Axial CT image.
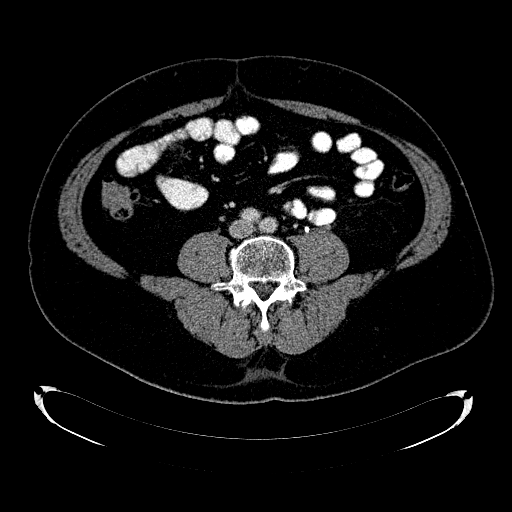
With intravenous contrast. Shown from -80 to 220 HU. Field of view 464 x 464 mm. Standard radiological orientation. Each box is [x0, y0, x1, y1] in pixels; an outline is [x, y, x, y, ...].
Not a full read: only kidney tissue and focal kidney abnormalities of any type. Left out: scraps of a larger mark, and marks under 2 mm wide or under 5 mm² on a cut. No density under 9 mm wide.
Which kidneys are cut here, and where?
This slice is less than 3 cm below the level of the kidneys and shows no kidney.
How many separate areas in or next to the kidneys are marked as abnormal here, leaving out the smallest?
None.